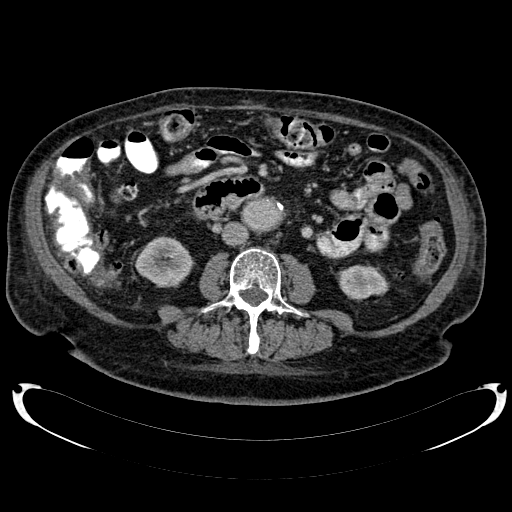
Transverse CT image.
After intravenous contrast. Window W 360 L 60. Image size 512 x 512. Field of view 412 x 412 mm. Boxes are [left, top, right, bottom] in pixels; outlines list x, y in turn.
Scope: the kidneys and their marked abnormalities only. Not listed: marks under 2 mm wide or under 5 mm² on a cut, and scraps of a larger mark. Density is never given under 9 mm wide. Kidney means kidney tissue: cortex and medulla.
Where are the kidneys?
The right renal parenchyma is at [134, 235, 193, 289], cut through its lower pole. Left kidney [337, 263, 390, 301]; the slice crosses its lower pole.
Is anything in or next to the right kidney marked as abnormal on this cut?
None to list on this cut.
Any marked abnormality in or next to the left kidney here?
No. No focal lesion is recorded in the left kidney on this cut.